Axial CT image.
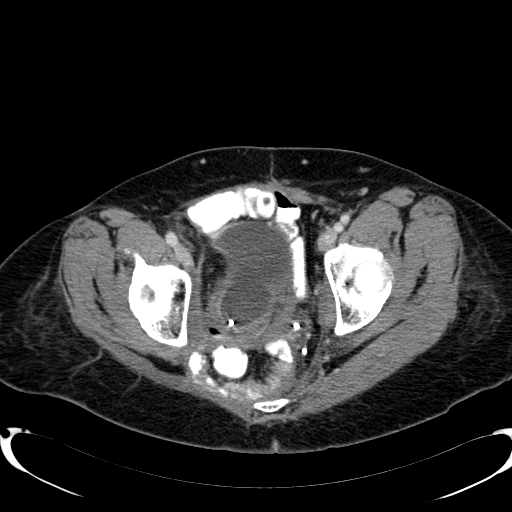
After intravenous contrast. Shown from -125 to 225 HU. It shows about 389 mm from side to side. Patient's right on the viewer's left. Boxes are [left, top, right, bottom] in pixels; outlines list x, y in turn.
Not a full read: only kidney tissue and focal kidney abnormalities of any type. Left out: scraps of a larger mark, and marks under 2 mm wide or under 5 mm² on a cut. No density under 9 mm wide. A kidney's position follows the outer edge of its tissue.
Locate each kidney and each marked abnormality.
No kidney is on this slice, which lies roughly 16 cm below the level of the kidneys.